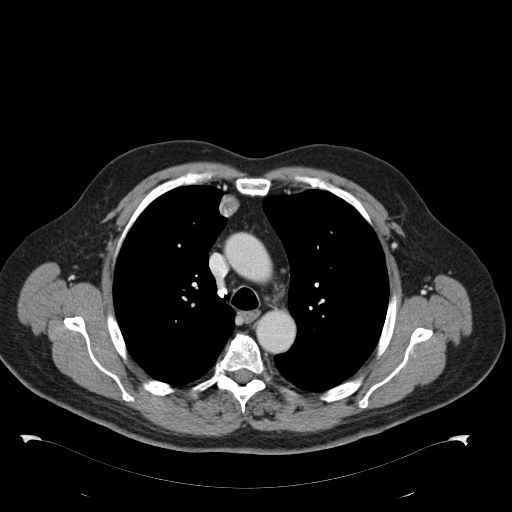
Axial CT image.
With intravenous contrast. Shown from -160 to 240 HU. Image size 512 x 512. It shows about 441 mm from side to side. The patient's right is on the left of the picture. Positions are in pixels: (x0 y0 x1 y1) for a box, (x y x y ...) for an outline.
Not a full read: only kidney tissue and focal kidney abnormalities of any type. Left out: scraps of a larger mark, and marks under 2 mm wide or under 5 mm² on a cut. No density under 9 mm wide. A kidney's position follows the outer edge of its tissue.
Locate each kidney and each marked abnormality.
This slice is roughly 16 cm above the level of the kidneys and shows no kidney.